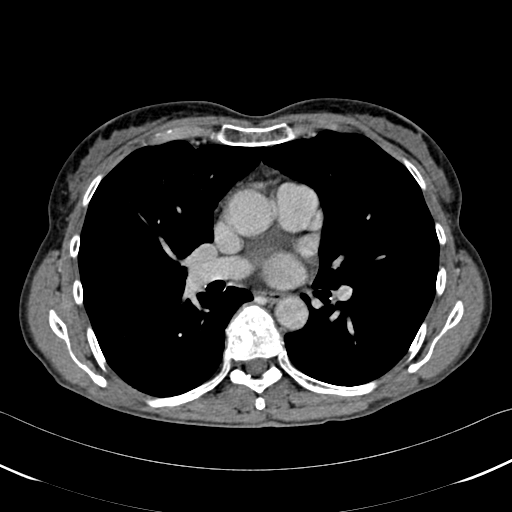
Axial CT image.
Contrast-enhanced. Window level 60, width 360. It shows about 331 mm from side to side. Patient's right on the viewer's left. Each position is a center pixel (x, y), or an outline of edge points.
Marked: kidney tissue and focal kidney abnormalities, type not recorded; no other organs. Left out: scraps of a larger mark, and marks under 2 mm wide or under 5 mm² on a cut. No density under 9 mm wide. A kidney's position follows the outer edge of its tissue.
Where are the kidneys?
The slice lies above the level of the kidneys, by about 13 cm; no kidney tissue is cut.
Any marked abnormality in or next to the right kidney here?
No.
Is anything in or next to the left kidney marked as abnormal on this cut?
No.